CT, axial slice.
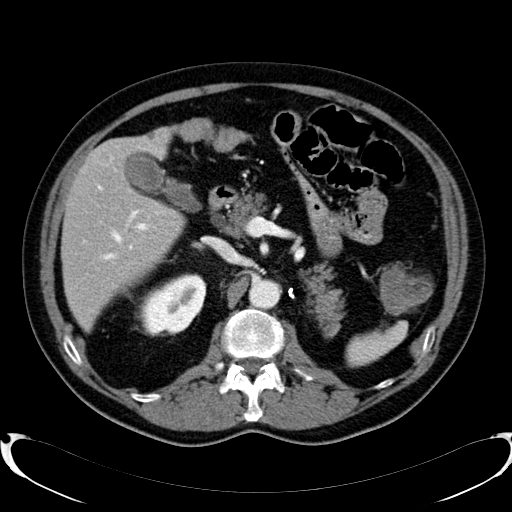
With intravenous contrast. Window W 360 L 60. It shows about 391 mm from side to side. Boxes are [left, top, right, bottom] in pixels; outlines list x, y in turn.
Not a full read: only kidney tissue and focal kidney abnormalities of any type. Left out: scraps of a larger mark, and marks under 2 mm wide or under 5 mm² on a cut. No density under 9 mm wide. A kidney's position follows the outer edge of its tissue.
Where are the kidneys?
Right kidney [139, 274, 208, 335]; the slice crosses its upper third. No left kidney on this image.
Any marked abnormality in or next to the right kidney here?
None to list on this cut.
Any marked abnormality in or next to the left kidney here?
No.